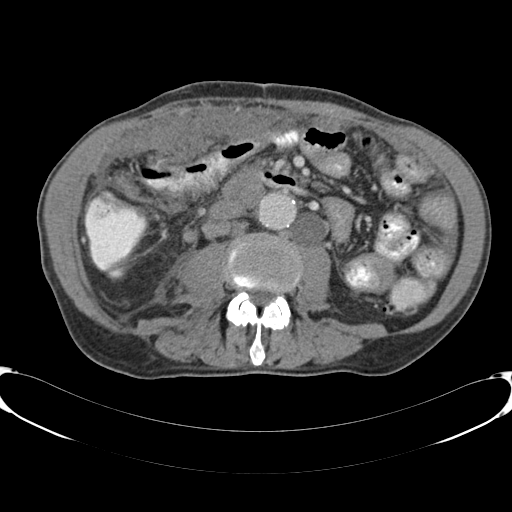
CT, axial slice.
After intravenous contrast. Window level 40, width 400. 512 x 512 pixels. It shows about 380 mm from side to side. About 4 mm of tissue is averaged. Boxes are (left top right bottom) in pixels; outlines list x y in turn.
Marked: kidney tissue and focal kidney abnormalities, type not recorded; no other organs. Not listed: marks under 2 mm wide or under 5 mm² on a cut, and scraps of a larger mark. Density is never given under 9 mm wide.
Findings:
No kidney is on this slice, which lies less than 3 cm below the level of the kidneys.